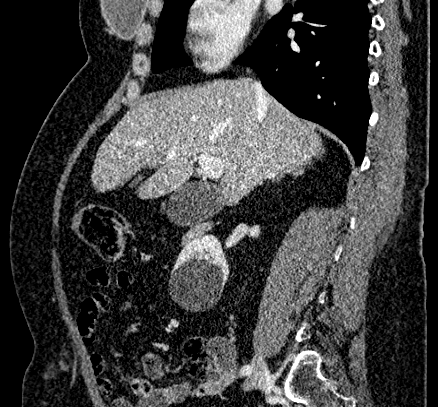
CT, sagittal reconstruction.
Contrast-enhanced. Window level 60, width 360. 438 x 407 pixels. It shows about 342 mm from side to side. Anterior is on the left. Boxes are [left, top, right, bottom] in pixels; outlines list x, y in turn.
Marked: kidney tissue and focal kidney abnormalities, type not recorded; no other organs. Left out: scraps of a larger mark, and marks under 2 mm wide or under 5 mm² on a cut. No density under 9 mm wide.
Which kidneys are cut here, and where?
Right kidney tissue: outline [202, 236, 213, 236, 219, 242, 222, 248, 224, 258, 229, 269, 228, 279, 224, 284, 219, 268, 205, 261, 196, 261, 188, 263, 181, 267, 171, 276, 176, 260, 184, 248, 193, 239].
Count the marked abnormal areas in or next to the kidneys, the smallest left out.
One.
- 42 mm focal lesion of the right kidney, outline [192, 261, 207, 261, 217, 265, 221, 270, 224, 282, 220, 295, 215, 304, 206, 310, 199, 312, 188, 310, 181, 306, 173, 297, 171, 291, 171, 280, 174, 273, 181, 266]; attenuation near 5 HU, lower than the kidney tissue beside it (about 135 HU).